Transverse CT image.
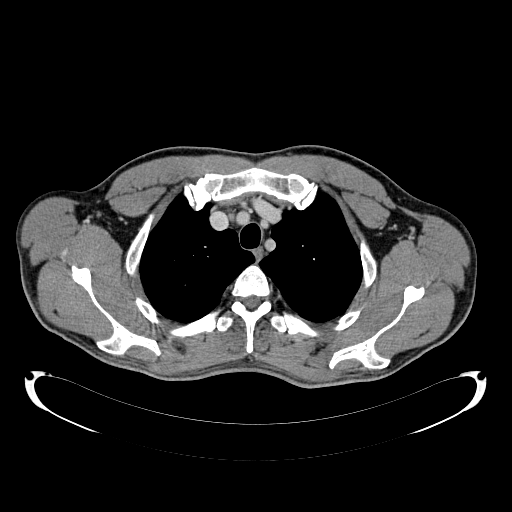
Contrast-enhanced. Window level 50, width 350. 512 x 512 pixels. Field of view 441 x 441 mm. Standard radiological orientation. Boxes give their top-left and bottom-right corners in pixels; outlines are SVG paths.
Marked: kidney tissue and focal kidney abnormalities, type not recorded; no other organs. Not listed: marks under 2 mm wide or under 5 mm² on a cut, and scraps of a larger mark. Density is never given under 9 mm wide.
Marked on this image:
This slice is about 25 cm above the level of the kidneys and shows no kidney.